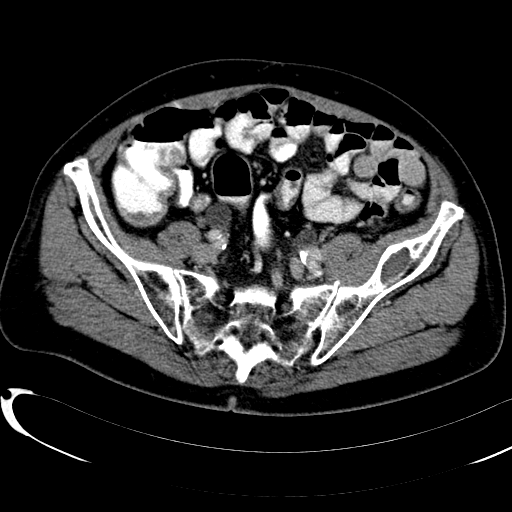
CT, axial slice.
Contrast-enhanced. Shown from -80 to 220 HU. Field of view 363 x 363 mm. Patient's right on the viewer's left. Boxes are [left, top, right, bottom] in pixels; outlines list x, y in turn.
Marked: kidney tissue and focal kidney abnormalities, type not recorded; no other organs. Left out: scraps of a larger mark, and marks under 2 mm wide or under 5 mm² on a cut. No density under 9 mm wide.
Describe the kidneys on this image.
No kidney is on this slice, which lies about 5 cm below the level of the kidneys.